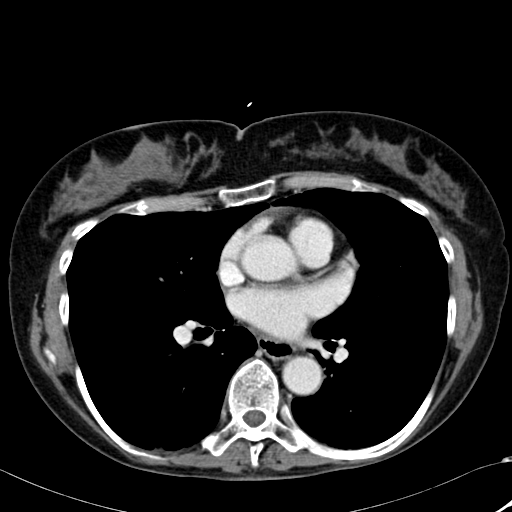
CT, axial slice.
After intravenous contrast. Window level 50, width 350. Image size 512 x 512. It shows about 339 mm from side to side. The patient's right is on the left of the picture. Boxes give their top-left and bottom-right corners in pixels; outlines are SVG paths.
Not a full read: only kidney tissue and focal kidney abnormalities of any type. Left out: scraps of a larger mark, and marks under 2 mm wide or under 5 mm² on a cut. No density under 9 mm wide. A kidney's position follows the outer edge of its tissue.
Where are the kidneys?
No kidney is on this slice, which lies roughly 12 cm above the level of the kidney.
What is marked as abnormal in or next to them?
None.